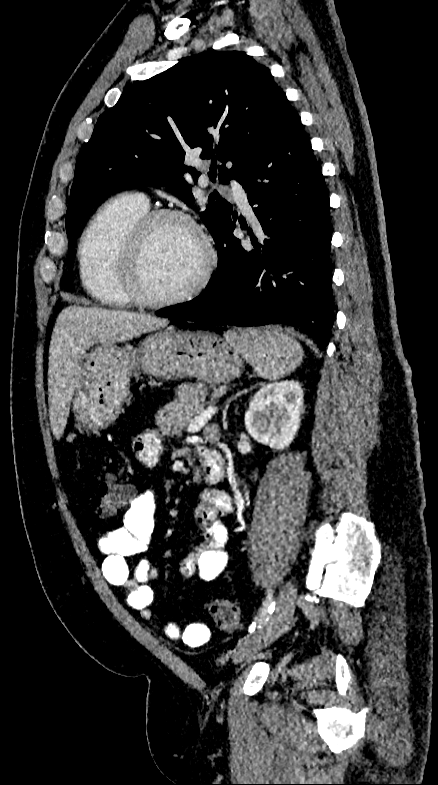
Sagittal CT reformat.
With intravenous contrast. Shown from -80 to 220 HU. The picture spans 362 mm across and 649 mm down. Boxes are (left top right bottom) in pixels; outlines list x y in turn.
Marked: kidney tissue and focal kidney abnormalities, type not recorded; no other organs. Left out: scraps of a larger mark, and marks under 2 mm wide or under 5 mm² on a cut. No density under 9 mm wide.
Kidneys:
The left renal parenchyma is at (244 377 306 451).
No focal abnormality is marked in the left kidney on this image.